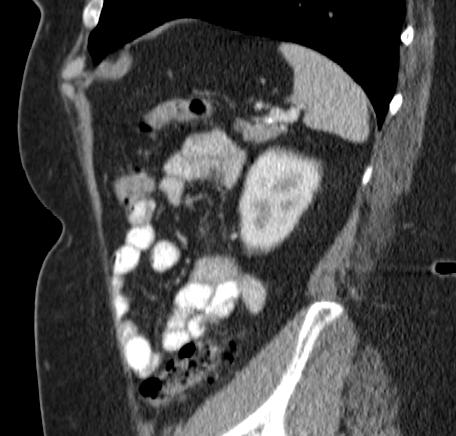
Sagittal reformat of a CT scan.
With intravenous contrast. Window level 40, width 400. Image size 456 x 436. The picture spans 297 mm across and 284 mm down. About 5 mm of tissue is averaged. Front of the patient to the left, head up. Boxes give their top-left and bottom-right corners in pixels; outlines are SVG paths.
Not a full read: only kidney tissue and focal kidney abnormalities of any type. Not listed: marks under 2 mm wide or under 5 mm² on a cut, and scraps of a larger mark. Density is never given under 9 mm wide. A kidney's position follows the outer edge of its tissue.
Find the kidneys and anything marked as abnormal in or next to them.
Left kidney tissue: x1=237 y1=146 x2=324 y2=254.
The left kidney shows no marked focal abnormality here.